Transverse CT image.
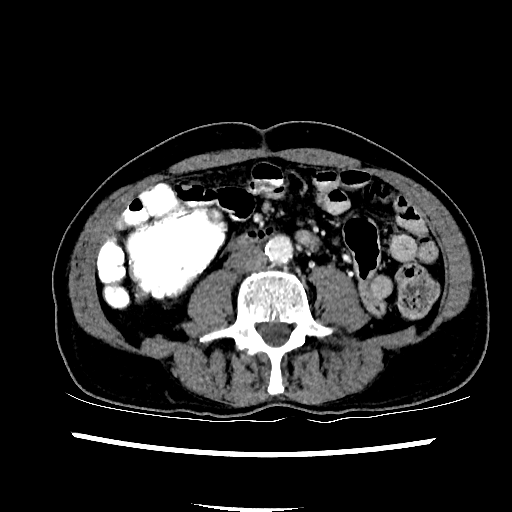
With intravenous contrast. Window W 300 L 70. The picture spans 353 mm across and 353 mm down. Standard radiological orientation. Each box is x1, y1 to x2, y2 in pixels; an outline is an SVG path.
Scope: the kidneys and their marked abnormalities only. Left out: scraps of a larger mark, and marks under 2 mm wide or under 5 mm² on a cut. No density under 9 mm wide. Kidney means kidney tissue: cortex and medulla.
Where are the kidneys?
No kidney is on this slice, which lies less than 3 cm below the level of the kidneys.
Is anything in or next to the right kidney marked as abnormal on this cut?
No.
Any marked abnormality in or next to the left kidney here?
No.